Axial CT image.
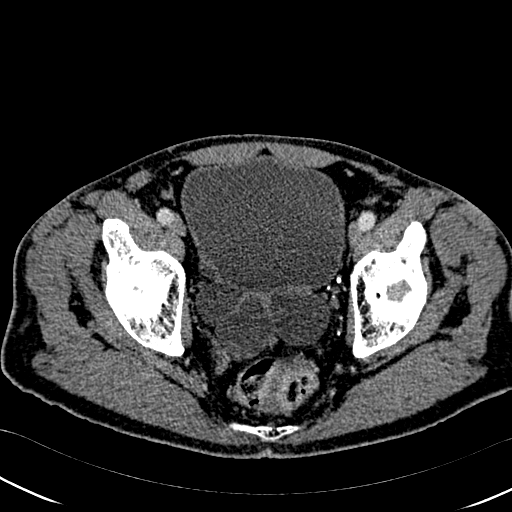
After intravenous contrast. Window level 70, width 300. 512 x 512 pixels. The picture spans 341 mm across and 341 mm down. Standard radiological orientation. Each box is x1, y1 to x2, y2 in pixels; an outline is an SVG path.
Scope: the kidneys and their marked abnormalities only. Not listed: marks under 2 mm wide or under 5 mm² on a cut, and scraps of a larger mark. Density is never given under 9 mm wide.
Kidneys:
No kidney is on this slice, which lies roughly 15 cm below the level of the kidneys.